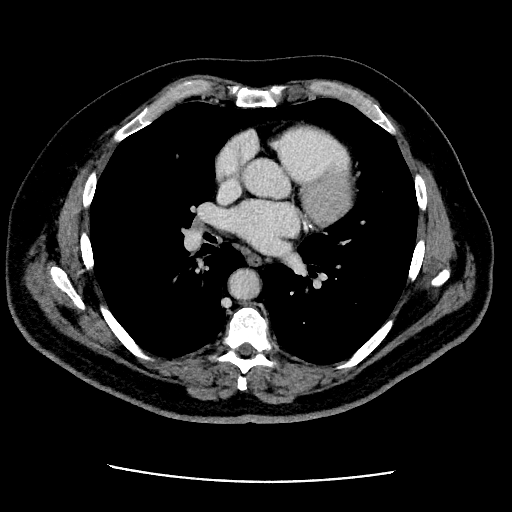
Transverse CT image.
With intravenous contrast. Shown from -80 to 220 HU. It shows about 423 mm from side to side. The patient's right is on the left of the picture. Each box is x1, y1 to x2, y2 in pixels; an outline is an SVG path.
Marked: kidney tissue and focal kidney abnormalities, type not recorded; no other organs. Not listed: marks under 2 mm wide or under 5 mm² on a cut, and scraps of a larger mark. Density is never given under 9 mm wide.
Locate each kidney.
This slice is roughly 13 cm above the level of the kidneys and shows no kidney.
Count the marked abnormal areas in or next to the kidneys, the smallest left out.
None.